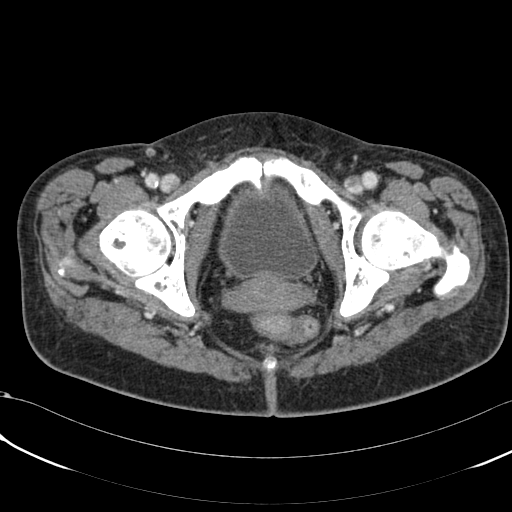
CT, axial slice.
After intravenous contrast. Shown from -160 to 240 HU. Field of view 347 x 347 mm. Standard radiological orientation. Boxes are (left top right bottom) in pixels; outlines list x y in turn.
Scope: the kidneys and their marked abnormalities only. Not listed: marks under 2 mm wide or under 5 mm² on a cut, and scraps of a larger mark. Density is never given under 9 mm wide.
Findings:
This slice is about 15 cm below the level of the kidneys and shows no kidney.